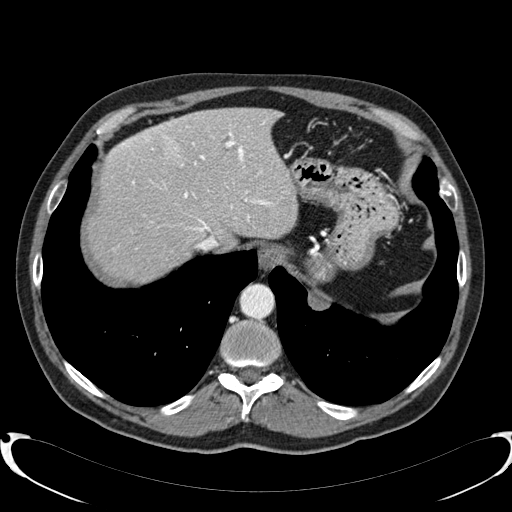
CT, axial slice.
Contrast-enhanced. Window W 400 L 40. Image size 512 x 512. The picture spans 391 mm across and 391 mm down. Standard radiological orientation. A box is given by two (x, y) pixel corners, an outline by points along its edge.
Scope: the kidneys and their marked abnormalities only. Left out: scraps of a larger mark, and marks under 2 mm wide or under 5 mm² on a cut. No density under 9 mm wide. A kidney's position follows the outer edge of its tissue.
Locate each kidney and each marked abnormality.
No kidney is on this slice, which lies roughly 6 cm above the level of the kidney.